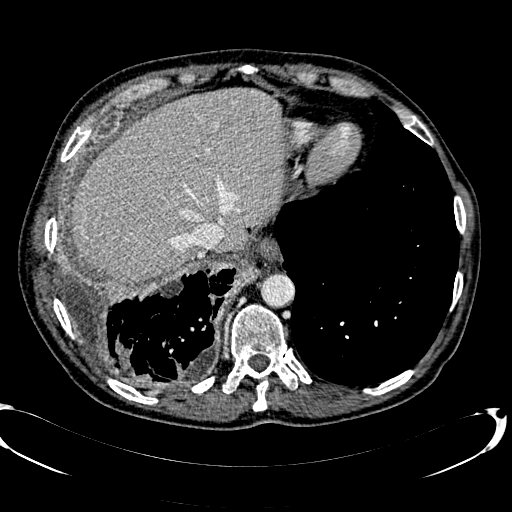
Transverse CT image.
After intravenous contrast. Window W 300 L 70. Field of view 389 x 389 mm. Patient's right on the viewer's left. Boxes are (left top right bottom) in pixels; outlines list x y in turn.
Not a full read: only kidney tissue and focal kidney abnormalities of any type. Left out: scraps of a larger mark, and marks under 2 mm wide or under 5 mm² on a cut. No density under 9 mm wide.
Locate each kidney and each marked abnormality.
The slice lies above the level of the kidney, by roughly 4 cm; no kidney tissue is cut.